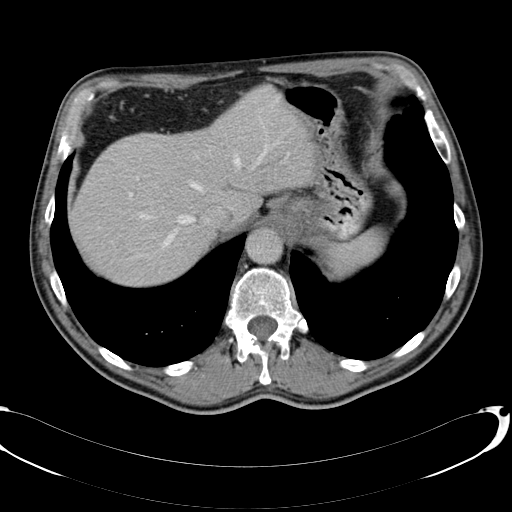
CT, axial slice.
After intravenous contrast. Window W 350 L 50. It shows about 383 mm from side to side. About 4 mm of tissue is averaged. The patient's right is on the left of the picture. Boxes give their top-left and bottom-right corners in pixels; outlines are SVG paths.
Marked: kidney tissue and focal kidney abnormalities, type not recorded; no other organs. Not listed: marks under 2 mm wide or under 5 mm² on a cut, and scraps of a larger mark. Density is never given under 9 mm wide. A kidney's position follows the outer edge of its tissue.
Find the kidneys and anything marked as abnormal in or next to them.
No kidney is on this slice, which lies about 3 cm above the level of the kidneys.